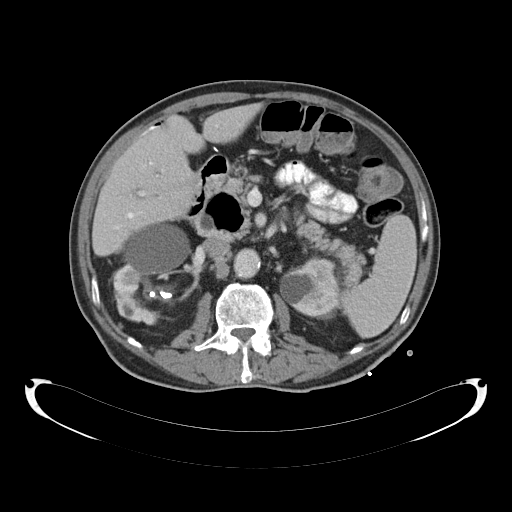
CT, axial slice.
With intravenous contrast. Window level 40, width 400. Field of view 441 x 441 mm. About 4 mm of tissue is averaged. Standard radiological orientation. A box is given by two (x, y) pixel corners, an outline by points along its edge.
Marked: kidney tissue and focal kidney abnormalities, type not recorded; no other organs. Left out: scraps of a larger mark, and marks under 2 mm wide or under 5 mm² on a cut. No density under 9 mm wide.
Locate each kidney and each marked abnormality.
Right kidney tissue: outline (127, 264) (139, 271) (151, 273) (150, 276) (144, 276) (141, 279) (140, 286) (134, 294) (134, 297) (139, 307) (154, 313) (156, 320) (152, 325) (148, 325) (144, 322) (137, 322) (128, 319) (127, 316) (131, 316) (135, 312) (131, 308) (125, 305) (122, 308) (126, 317) (121, 316) (118, 312) (118, 306) (114, 295) (118, 296) (120, 293) (117, 290) (114, 290) (114, 273) (116, 273). Left kidney tissue: outline (316, 258) (329, 260) (335, 264) (334, 277) (339, 286) (339, 308) (337, 310) (332, 311) (332, 312) (335, 313) (333, 316) (334, 318) (309, 317) (296, 312) (298, 311) (293, 310) (289, 304) (295, 304) (300, 302) (313, 289) (312, 280) (308, 276) (304, 274) (301, 275) (290, 273) (308, 261), cut through its upper pole.
The right kidney has a focal lesion of 6 x 5 mm, lateral part, at (113, 289)-(121, 297). Focal lesion of the right kidney, at (121, 304)-(136, 317); seen only at its margin on this cut. Focal lesion of the right kidney, 58 x 43 mm, outline (153, 223) (161, 225) (173, 225) (181, 229) (189, 237) (190, 249) (185, 260) (179, 267) (161, 273) (144, 273) (134, 269) (127, 263) (125, 259) (124, 248) (126, 242) (133, 231) (138, 231) (144, 226); about 15 HU inside, close to water in density, hypodense to the adjacent parenchyma (75 HU). Focal lesion of the left kidney, medial part, 29 x 26 mm, at (279, 273)-(314, 305); about 0 HU inside, close to water in density, lower than the kidney tissue beside it (about 90 HU).